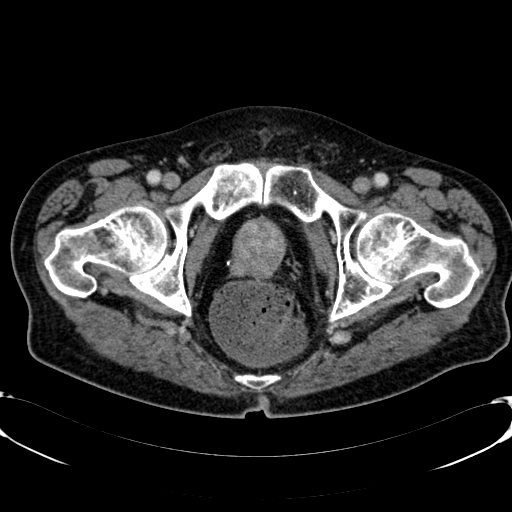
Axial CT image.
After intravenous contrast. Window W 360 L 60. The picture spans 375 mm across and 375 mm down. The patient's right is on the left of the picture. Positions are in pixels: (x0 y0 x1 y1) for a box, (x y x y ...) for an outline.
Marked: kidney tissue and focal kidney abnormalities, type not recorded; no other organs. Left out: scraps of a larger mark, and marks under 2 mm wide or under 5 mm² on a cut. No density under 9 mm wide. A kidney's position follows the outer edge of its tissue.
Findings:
No kidney is on this slice, which lies about 18 cm below the level of the kidneys.